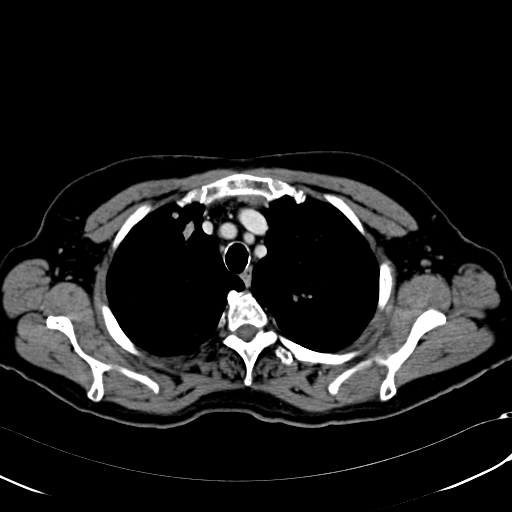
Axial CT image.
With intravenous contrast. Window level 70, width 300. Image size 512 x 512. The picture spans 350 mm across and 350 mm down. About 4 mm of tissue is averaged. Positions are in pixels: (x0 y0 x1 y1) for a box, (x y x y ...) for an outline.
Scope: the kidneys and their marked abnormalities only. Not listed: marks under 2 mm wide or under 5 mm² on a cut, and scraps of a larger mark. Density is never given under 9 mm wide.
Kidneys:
This slice is about 23 cm above the level of the kidneys and shows no kidney.